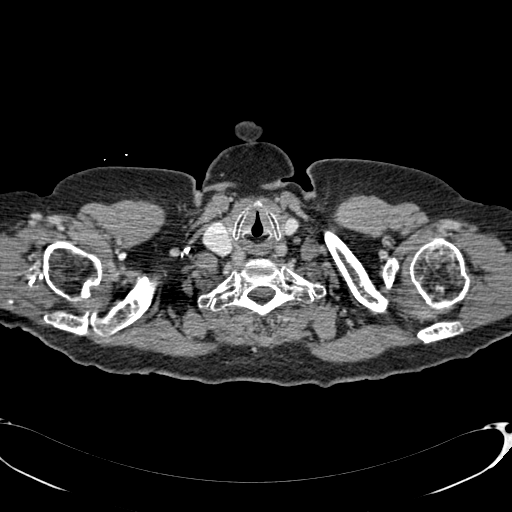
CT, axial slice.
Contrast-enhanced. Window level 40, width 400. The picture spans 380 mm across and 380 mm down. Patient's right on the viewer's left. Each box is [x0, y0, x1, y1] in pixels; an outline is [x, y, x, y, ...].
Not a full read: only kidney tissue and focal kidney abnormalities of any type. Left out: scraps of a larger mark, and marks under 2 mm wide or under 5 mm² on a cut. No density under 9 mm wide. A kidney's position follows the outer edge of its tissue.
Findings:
This slice is roughly 27 cm above the level of the kidneys and shows no kidney.